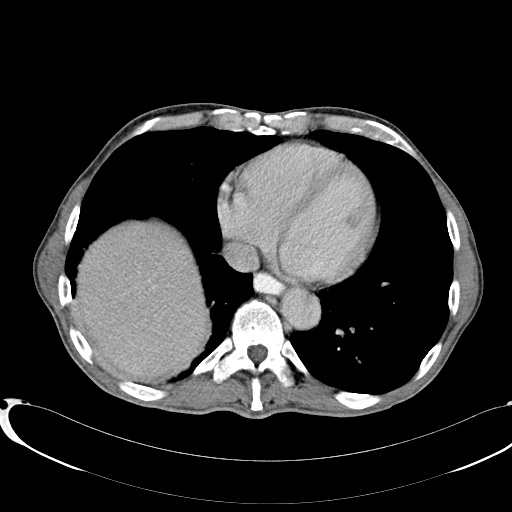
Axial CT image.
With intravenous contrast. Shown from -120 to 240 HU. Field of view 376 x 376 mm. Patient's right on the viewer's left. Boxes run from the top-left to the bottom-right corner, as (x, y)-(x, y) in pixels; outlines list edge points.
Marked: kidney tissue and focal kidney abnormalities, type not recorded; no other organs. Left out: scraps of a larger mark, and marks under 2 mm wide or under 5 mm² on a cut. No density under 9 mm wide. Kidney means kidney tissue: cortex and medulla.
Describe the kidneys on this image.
The slice lies above the level of the kidneys, by about 6 cm; no kidney tissue is cut.